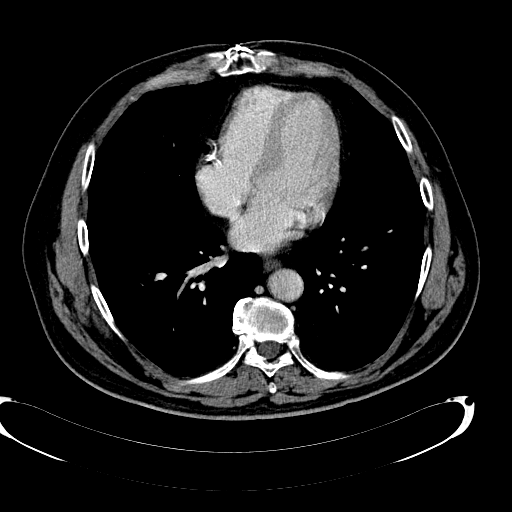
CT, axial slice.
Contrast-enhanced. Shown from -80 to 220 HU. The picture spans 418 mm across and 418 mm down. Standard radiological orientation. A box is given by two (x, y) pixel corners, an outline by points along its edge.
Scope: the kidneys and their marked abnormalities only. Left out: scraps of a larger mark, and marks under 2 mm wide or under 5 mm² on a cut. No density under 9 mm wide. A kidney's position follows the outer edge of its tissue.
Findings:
The slice lies above the level of the kidneys, by roughly 11 cm; no kidney tissue is cut.